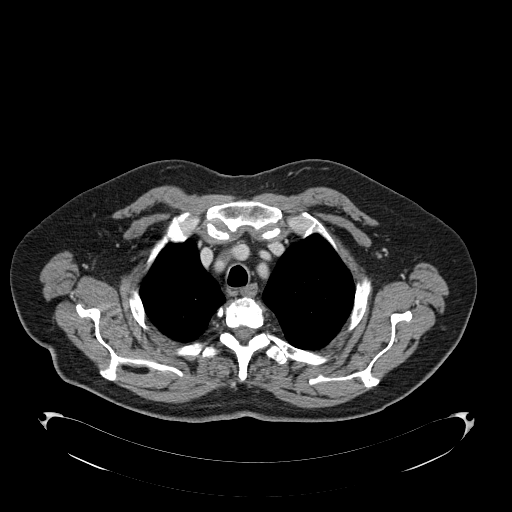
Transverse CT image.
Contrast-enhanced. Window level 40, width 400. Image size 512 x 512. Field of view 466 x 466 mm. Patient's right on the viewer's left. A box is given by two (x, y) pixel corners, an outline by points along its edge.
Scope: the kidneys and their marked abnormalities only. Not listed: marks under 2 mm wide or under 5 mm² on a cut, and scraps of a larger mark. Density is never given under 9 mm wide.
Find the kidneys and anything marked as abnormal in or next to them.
No kidney is on this slice, which lies roughly 27 cm above the level of the kidneys.